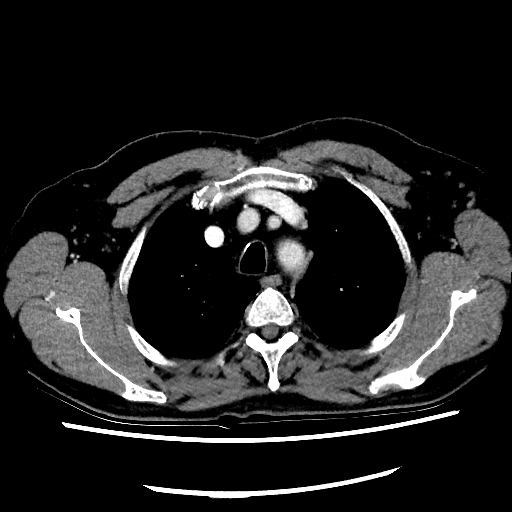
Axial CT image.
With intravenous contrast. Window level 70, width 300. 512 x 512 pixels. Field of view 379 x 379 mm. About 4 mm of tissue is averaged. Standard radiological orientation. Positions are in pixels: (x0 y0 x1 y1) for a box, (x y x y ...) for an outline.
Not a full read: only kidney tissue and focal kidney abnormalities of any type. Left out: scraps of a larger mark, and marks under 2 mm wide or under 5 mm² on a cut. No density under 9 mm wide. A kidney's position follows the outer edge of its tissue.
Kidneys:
The slice lies above the level of the kidneys, by about 23 cm; no kidney tissue is cut.